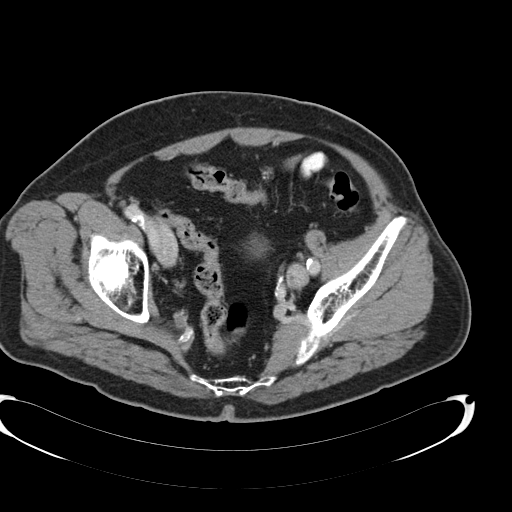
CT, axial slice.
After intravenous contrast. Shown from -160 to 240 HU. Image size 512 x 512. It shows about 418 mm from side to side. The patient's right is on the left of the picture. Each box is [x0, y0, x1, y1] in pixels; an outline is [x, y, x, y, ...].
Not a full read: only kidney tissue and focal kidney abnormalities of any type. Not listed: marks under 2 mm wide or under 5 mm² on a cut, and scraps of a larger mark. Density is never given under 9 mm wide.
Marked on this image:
No kidney is on this slice, which lies roughly 11 cm below the level of the kidneys.